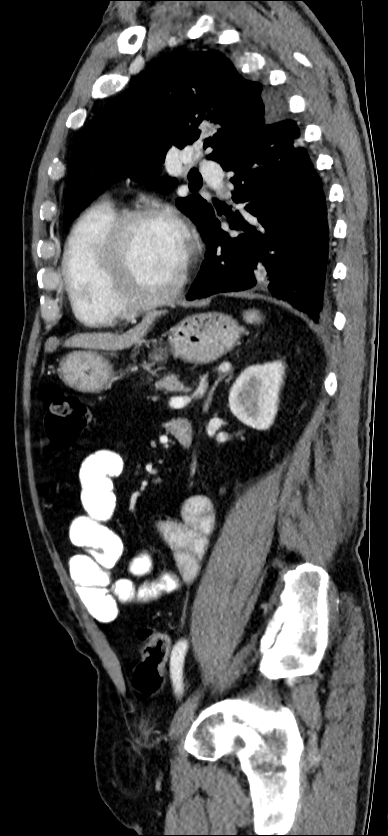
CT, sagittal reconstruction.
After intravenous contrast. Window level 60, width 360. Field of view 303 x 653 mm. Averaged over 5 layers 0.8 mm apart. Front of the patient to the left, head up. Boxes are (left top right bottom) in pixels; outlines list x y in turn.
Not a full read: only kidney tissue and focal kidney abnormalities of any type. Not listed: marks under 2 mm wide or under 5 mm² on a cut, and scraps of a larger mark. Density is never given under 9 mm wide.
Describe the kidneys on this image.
The left renal parenchyma is at (227 359 287 433).
No focal abnormality is marked in the left kidney on this image.